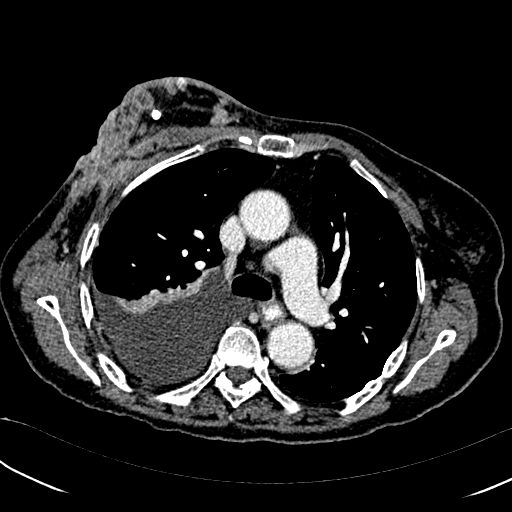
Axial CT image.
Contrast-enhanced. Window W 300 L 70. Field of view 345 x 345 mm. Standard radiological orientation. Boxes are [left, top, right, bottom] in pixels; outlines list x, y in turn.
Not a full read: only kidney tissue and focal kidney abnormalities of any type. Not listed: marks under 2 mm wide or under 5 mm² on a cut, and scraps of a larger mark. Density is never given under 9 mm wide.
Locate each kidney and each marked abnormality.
The slice lies above the level of the kidney, by about 15 cm; no kidney tissue is cut.